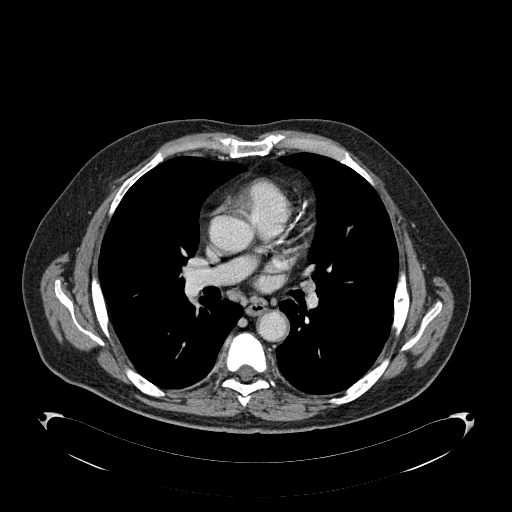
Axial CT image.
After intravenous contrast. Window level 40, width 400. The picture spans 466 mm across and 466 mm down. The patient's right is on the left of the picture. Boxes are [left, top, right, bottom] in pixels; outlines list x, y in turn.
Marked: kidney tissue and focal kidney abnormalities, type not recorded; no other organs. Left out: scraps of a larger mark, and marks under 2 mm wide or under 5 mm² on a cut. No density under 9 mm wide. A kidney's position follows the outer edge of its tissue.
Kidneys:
This slice is about 18 cm above the level of the kidneys and shows no kidney.